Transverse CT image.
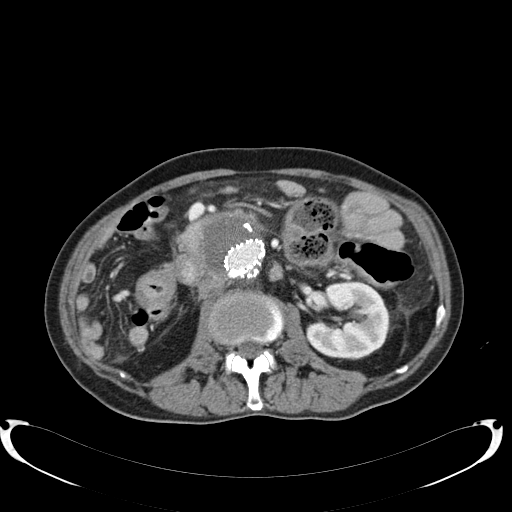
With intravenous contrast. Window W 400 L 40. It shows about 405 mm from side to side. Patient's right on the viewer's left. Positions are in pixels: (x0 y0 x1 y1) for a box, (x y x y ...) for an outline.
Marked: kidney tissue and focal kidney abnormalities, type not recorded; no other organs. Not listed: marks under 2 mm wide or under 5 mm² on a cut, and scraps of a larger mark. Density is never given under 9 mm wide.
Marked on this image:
There is no right kidney. Left kidney tissue: outline (354 282 362 282 368 284 382 297 384 305 386 306 388 311 389 321 386 340 384 341 384 344 381 348 364 358 349 359 329 357 328 355 320 353 308 341 308 326 311 324 315 324 316 322 324 322 327 326 331 327 332 329 342 330 344 326 349 322 354 322 355 324 361 324 365 317 361 314 358 308 359 308 356 305 345 309 336 308 333 305 333 303 329 300 326 293 327 287 331 286 332 284), cut through its middle third.
Lesion of the left kidney, anterior part, 1.0 x 0.9 cm, at (347 306 362 320).